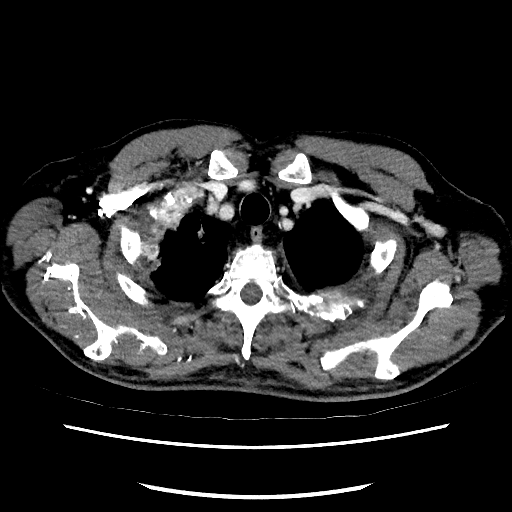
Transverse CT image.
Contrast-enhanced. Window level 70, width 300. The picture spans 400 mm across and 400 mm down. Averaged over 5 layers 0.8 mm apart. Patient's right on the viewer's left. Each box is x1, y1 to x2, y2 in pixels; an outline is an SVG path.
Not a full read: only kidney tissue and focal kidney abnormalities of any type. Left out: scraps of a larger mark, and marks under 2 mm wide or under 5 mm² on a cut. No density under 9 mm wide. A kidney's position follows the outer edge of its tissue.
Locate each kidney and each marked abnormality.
No kidney is on this slice, which lies about 22 cm above the level of the kidneys.